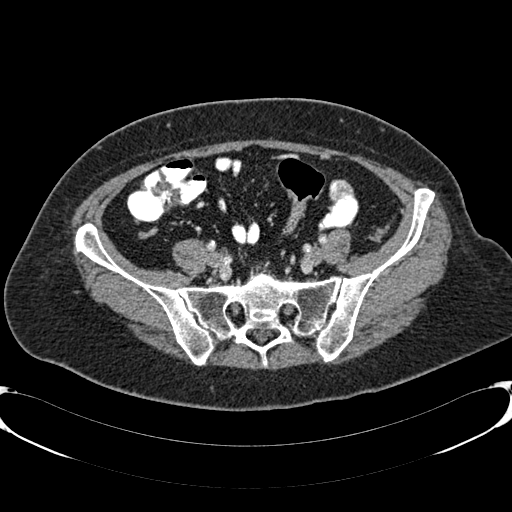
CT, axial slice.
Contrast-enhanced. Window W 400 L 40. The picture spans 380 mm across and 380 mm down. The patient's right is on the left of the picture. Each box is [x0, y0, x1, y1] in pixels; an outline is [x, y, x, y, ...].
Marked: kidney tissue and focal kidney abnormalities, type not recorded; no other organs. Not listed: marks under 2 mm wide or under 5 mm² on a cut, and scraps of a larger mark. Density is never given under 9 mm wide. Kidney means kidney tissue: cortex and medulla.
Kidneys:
The slice lies below the level of the kidney, by roughly 6 cm; no kidney tissue is cut.